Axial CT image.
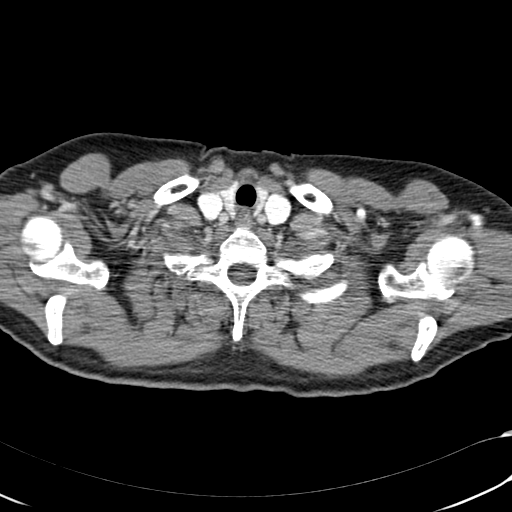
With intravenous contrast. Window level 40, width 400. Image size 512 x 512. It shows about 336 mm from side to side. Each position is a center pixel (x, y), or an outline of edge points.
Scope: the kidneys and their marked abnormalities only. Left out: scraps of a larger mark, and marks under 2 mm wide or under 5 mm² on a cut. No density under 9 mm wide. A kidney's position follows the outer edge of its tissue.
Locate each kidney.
This slice is about 26 cm above the level of the kidneys and shows no kidney.
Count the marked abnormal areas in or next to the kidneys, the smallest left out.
None.